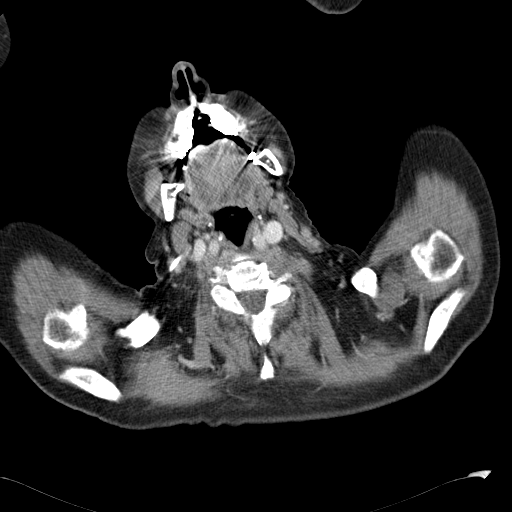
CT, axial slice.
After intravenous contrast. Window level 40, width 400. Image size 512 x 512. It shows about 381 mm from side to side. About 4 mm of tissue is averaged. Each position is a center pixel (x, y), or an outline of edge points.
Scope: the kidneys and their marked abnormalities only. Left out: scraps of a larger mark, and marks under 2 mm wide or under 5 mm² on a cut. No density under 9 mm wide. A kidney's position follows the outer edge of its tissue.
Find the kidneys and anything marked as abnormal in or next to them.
No kidney is on this slice, which lies about 23 cm above the level of the kidneys.